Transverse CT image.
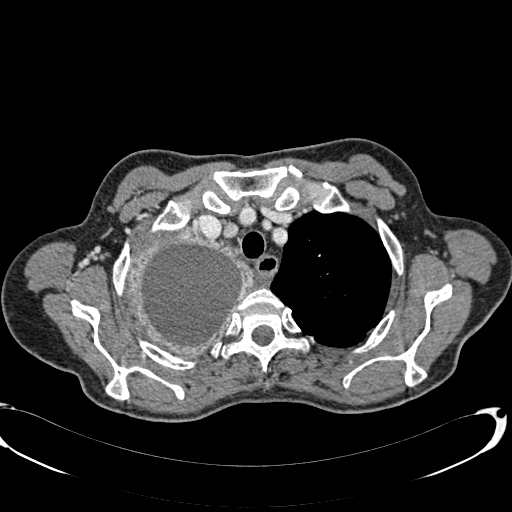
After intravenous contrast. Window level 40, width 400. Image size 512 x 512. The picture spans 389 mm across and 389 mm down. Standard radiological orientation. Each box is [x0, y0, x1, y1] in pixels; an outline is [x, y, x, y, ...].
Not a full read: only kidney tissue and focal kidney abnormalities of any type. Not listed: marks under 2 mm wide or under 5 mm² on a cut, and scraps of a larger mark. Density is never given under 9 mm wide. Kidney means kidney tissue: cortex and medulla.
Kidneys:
No kidney is on this slice, which lies roughly 24 cm above the level of the kidney.